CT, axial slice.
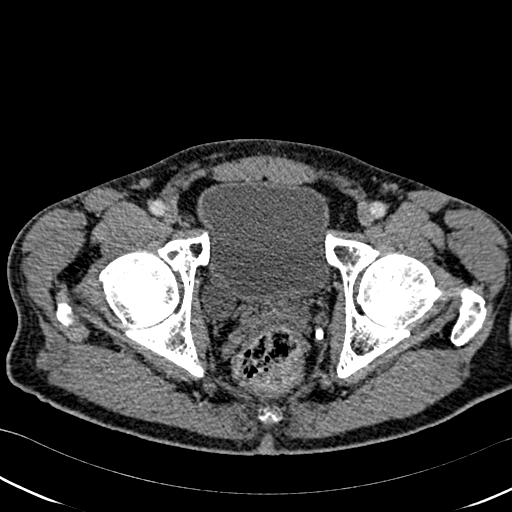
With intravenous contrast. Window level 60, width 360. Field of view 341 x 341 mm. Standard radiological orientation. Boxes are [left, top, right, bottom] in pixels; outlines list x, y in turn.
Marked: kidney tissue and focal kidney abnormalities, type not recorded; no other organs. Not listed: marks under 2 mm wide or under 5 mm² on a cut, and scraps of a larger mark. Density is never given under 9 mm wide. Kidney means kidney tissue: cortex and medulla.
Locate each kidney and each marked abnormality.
The slice lies below the level of the kidneys, by roughly 18 cm; no kidney tissue is cut.